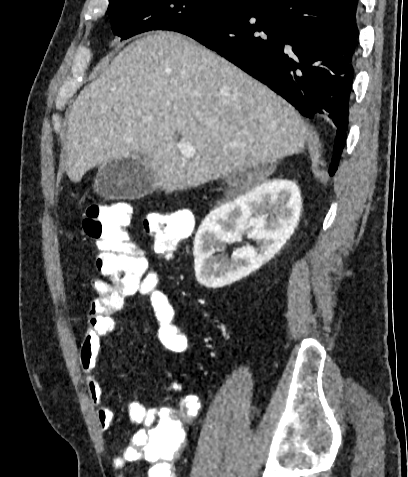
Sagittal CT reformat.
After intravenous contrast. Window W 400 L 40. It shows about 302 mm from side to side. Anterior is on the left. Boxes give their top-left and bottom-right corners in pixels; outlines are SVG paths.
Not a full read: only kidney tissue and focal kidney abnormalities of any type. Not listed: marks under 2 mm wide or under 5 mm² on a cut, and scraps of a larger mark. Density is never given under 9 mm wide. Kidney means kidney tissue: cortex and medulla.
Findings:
Right kidney tissue: outline M276 178H287L293 181L298 186L300 191V217L296 228L287 243L274 258H272L251 275L246 276L231 285L217 289H209L201 286L197 282L195 276V259L193 257V243L195 241L196 233L205 217L213 209L222 206L227 201H232L233 199L245 194L253 187Z.
| Finding and side | Description | Size on this cut | Attenuation | Position |
|---|---|---|---|---|
| mass next to the right kidney | probably arising from the adrenal gland | 53 by 19 mm | average density 40 HU, hypodense to the adjacent parenchyma (185 HU) | outline M248 166H274L275 171L267 176L258 185L243 195L235 198L233 201H227L221 207L216 208L215 206L218 203L226 200L229 198L228 197L229 186L226 177H230L234 169Z |